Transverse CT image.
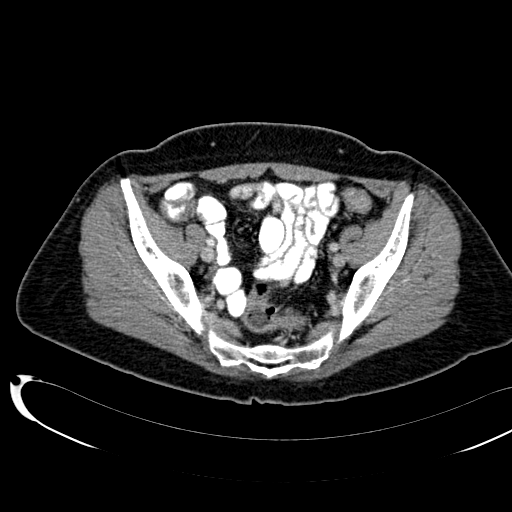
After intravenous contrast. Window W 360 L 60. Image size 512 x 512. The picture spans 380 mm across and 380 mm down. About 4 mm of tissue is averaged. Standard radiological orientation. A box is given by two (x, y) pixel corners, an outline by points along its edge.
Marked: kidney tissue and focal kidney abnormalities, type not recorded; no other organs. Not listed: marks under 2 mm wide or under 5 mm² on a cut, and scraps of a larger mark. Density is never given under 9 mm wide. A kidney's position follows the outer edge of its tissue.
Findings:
The slice lies below the level of the kidneys, by roughly 11 cm; no kidney tissue is cut.